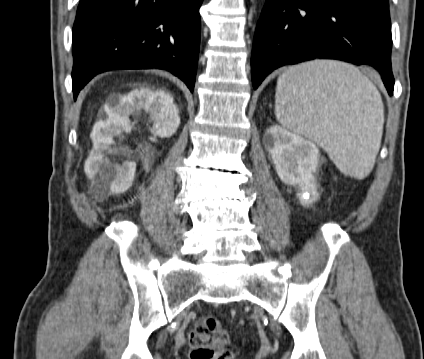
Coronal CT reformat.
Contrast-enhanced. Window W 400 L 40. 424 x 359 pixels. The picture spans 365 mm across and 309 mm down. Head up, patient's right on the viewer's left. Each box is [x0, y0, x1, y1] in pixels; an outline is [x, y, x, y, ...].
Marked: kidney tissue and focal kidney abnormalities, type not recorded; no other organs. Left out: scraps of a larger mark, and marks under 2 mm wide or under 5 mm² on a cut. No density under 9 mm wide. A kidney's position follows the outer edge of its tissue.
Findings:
Right kidney tissue: in two parts, outline [124, 84, 147, 84, 150, 87, 167, 87, 172, 92, 179, 108, 180, 117, 178, 127, 172, 136, 169, 136, 167, 138, 153, 138, 151, 137, 153, 135, 154, 131, 155, 120, 147, 111, 139, 107, 137, 108, 128, 118, 131, 130, 113, 139, 111, 149, 105, 151, 110, 155, 111, 162, 100, 164, 98, 170, 95, 172, 95, 178, 91, 180, 86, 176, 86, 173, 84, 171, 84, 162, 87, 155, 91, 151, 93, 145, 91, 132, 98, 118, 105, 119, 109, 117, 103, 106, 104, 102, 106, 100, 108, 101, 108, 106, 110, 108, 115, 108, 121, 102, 119, 93, 130, 91, 130, 89, 126, 85] and outline [127, 160, 134, 162, 136, 167, 133, 185, 121, 195, 110, 195, 111, 184, 114, 180, 114, 177, 117, 172, 115, 168, 115, 164, 121, 164]. Left kidney tissue: outline [272, 124, 281, 125, 290, 131, 315, 143, 316, 149, 320, 157, 319, 162, 317, 163, 317, 168, 319, 169, 317, 177, 321, 183, 321, 191, 319, 193, 319, 200, 313, 207, 302, 207, 299, 205, 297, 200, 298, 191, 295, 188, 283, 182, 278, 176, 271, 161, 268, 158, 268, 153, 263, 143, 268, 146, 274, 146, 276, 143, 274, 139, 269, 134, 263, 139, 261, 137, 267, 127, 269, 127].
- 36 by 23 mm focal lesion of the right kidney, lateral part, at [85, 161, 118, 203]; about 10 HU inside, close to water in density, darker than the nearby kidney tissue (about 80 HU).
- Focal lesion of the right kidney, 13 by 11 mm, at [96, 105, 111, 121]; about 10 HU inside, darker than the nearby kidney tissue (about 120 HU).
- Focal lesion of the right kidney, at [104, 91, 123, 109]; only its edge is cut here.
- Right renal focal lesion, lateral part, at [109, 121, 117, 126].
- The right kidney has a focal lesion of 6 by 4 mm, medial part, at [154, 95, 162, 104].
- Left renal focal lesion, at [262, 133, 277, 147]; seen only at its margin on this cut.